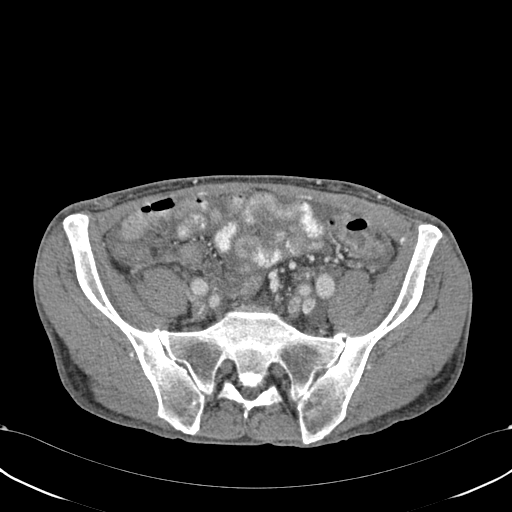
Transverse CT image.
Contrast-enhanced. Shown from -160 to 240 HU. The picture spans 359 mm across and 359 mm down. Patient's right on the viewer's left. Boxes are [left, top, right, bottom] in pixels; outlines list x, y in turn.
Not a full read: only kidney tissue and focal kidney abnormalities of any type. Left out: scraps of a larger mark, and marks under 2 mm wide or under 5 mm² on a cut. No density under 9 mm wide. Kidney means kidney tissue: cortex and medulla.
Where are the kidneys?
No kidney is on this slice, which lies roughly 6 cm below the level of the kidney.
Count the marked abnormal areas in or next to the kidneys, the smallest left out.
None.